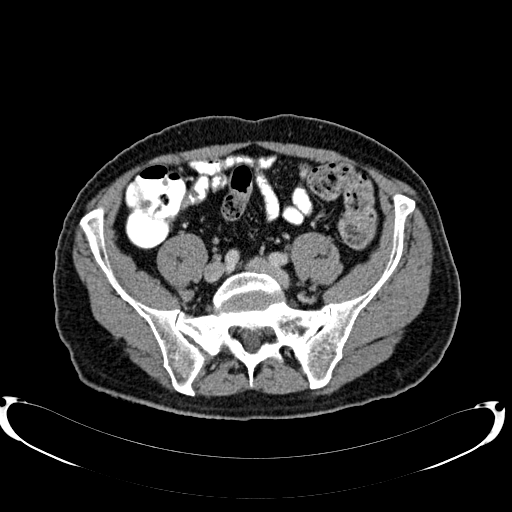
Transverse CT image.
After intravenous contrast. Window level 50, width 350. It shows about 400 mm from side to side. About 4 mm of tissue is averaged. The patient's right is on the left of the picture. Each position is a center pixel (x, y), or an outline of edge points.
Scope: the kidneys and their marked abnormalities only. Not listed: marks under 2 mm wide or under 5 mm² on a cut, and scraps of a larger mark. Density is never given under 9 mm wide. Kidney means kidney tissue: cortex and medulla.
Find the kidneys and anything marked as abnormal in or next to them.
This slice is roughly 7 cm below the level of the kidneys and shows no kidney.